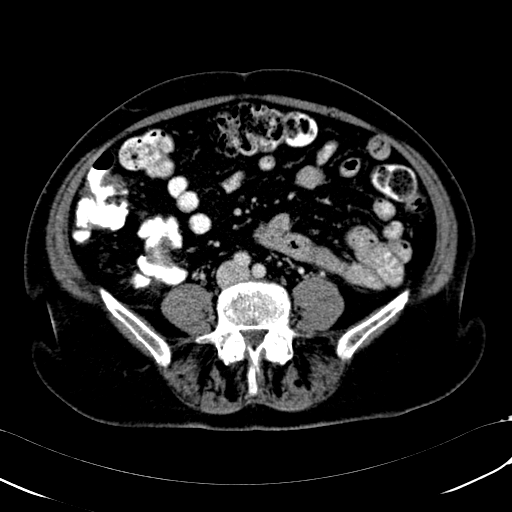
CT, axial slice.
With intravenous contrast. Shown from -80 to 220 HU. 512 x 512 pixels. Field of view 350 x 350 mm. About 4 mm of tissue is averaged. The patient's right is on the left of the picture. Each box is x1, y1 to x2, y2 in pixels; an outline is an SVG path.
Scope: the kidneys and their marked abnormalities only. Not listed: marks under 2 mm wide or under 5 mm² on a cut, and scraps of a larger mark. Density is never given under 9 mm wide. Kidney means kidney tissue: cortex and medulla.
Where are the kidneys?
The slice lies below the level of the kidneys, by less than 3 cm; no kidney tissue is cut.
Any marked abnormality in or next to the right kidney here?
No.
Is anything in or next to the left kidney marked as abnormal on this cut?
No.